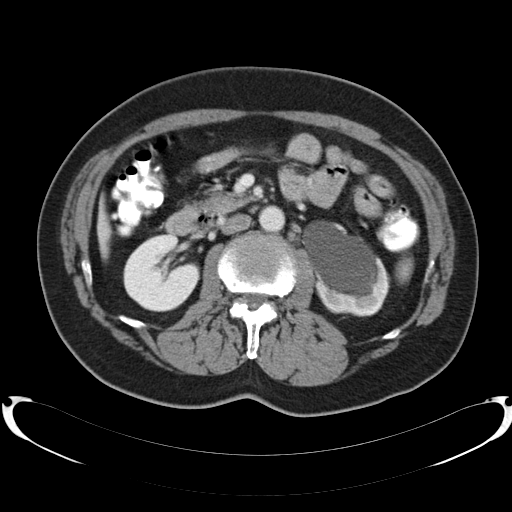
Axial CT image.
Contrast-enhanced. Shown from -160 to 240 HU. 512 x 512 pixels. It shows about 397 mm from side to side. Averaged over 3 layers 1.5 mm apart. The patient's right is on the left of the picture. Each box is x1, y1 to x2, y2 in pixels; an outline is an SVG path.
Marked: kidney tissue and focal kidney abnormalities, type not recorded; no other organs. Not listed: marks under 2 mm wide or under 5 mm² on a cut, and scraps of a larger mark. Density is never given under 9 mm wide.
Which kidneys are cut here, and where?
Right kidney x1=122 y1=233 x2=201 y2=314; the slice crosses its interpolar region. Left kidney x1=314 y1=256 x2=391 y2=319, at the level of its interpolar region.
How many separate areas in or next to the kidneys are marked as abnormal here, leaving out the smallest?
None.
No focal lesion is recorded in either kidney on this cut.